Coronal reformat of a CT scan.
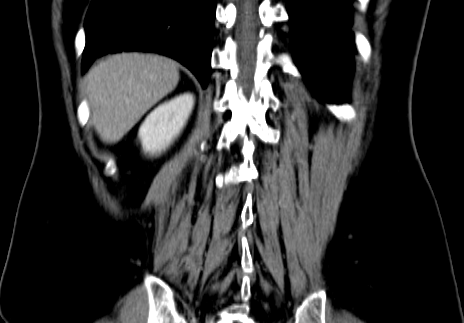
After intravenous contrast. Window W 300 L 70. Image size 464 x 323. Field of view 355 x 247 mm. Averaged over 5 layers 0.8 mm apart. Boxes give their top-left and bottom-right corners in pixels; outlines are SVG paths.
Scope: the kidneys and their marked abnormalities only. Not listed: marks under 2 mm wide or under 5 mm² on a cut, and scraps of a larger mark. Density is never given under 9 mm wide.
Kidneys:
The right renal parenchyma is at x1=137 y1=92 x2=196 y2=154. No left kidney on this image.
No focal abnormality is marked in the right kidney on this image.